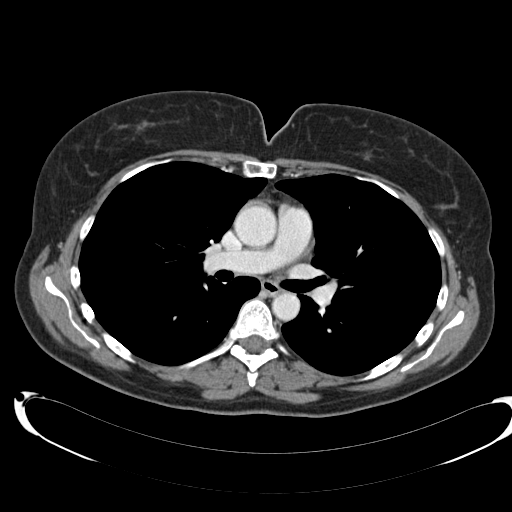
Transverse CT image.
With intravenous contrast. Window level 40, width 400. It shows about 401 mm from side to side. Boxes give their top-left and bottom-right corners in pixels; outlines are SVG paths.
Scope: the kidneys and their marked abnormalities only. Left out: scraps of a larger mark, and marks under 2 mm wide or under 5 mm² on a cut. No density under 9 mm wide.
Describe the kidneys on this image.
This slice is about 15 cm above the level of the kidneys and shows no kidney.